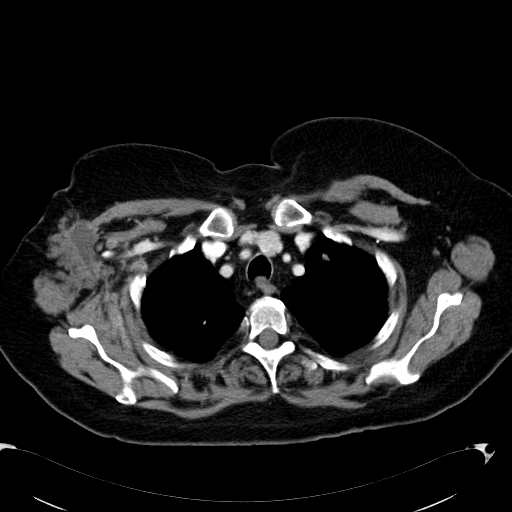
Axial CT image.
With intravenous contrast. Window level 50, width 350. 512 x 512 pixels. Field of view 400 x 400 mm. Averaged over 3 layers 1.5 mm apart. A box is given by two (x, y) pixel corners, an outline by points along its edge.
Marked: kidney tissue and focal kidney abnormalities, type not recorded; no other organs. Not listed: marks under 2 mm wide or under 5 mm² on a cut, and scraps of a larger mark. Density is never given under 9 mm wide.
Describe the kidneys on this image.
No kidney is on this slice, which lies about 21 cm above the level of the kidneys.